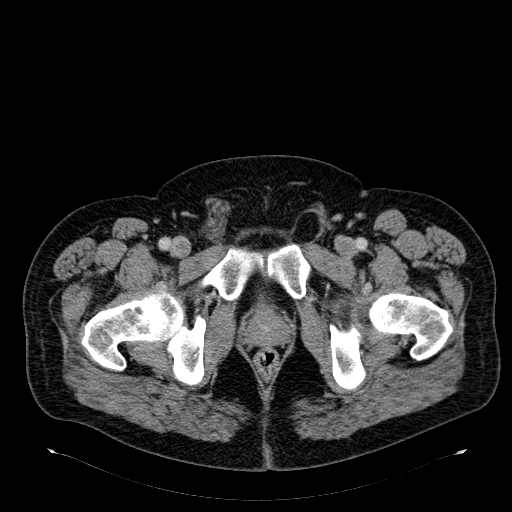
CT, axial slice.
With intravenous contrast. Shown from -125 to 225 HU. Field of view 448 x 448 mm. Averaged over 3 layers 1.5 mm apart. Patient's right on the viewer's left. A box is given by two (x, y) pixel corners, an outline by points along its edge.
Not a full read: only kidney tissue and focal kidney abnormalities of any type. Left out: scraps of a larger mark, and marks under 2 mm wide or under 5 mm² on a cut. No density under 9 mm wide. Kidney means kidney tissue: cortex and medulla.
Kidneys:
This slice is roughly 24 cm below the level of the kidneys and shows no kidney.